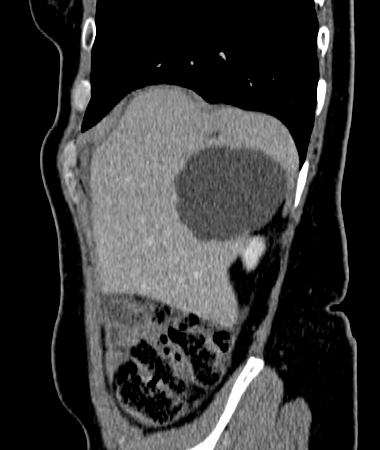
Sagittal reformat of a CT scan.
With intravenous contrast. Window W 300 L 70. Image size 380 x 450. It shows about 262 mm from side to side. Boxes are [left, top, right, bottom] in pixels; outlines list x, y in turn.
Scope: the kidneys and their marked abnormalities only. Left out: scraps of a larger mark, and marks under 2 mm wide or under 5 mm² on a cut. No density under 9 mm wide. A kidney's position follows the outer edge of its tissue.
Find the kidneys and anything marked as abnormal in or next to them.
Right kidney tissue: outline [254, 237, 258, 237, 264, 242, 264, 248, 263, 249, 264, 252, 261, 257, 257, 260, 254, 267, 247, 268, 244, 265, 244, 260, 243, 259, 244, 250, 248, 240, 252, 239].
The right kidney shows no marked lesion here.